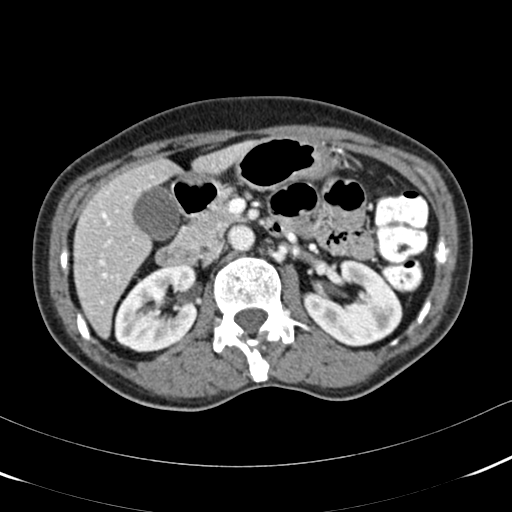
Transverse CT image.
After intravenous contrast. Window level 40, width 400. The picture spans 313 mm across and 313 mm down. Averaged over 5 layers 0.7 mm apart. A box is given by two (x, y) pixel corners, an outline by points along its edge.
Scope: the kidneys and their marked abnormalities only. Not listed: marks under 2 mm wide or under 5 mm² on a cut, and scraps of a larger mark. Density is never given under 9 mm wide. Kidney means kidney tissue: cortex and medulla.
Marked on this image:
Right kidney tissue: (113, 263)-(199, 354), cut through its interpolar region. Left kidney tissue: (302, 258)-(404, 347), cut through its interpolar region.
No focal abnormality is marked in the left kidney on this image.